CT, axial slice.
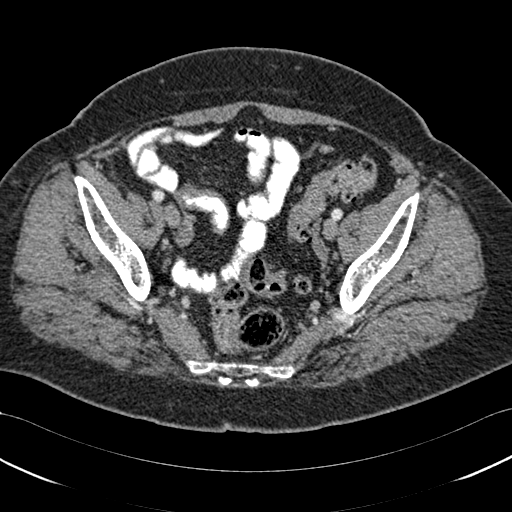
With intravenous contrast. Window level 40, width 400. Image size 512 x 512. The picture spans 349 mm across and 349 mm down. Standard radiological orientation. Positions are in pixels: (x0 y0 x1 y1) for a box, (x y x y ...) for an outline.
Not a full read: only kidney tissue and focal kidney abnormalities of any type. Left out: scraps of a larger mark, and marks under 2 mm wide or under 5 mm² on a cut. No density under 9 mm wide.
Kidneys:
This slice is roughly 11 cm below the level of the kidneys and shows no kidney.